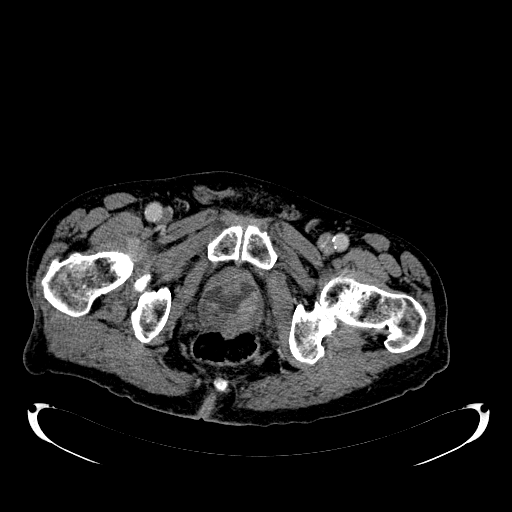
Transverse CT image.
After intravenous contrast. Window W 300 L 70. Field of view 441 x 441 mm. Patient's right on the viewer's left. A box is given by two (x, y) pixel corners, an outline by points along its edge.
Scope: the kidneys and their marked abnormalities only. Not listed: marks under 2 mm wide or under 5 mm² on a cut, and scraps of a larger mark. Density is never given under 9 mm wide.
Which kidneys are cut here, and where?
This slice is roughly 15 cm below the level of the kidneys and shows no kidney.
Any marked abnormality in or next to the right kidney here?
No.
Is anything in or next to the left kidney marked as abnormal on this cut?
No.